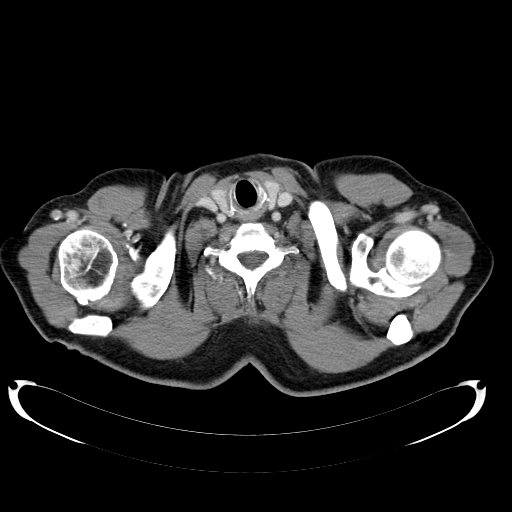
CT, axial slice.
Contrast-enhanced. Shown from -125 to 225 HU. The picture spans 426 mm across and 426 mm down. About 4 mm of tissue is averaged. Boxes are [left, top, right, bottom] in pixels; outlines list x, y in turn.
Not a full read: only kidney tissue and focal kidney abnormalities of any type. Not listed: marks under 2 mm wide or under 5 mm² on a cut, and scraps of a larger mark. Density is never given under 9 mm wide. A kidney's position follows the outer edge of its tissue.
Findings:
The slice lies above the level of the kidneys, by roughly 29 cm; no kidney tissue is cut.